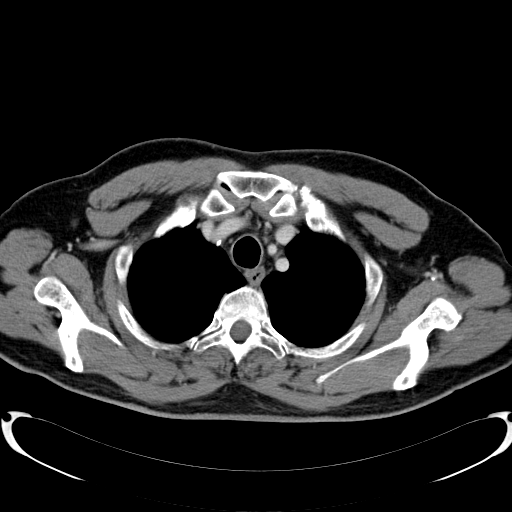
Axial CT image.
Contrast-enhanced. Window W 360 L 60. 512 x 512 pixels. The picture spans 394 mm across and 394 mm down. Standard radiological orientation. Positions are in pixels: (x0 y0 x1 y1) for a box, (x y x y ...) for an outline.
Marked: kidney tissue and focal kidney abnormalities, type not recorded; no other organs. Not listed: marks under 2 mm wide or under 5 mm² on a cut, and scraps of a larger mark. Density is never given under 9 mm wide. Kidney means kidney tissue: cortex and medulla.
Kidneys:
No kidney is on this slice, which lies roughly 23 cm above the level of the kidneys.